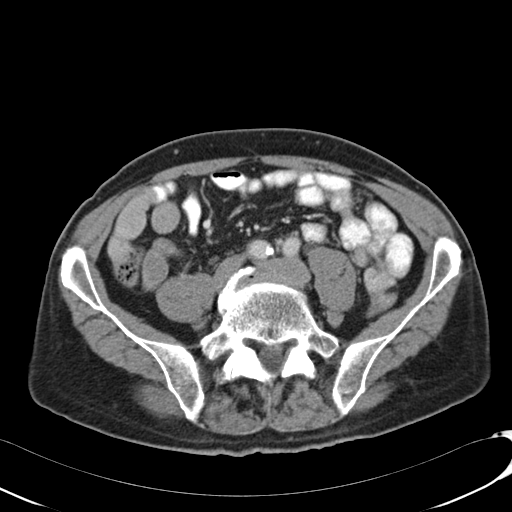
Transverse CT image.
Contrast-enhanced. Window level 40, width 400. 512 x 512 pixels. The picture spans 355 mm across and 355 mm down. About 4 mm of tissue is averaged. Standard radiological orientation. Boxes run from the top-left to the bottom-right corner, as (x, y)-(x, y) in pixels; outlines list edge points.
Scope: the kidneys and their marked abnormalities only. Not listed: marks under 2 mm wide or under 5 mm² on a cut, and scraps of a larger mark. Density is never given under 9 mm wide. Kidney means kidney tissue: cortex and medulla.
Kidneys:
The slice lies below the level of the kidneys, by about 5 cm; no kidney tissue is cut.